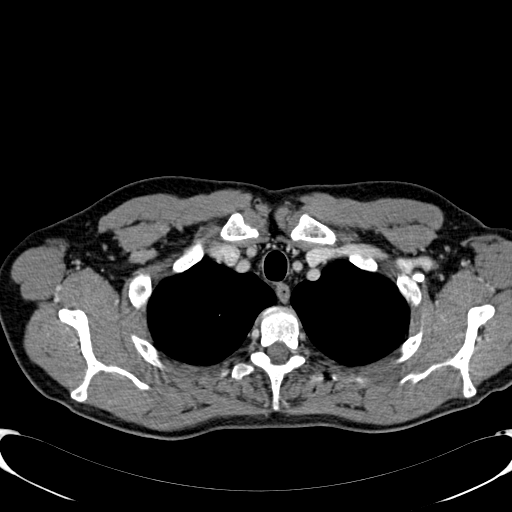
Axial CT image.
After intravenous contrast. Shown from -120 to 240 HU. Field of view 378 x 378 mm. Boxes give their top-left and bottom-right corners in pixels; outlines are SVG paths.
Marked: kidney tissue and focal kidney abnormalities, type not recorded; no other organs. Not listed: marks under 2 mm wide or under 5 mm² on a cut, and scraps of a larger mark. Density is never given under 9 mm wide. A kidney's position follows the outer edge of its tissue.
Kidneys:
No kidney is on this slice, which lies roughly 26 cm above the level of the kidney.